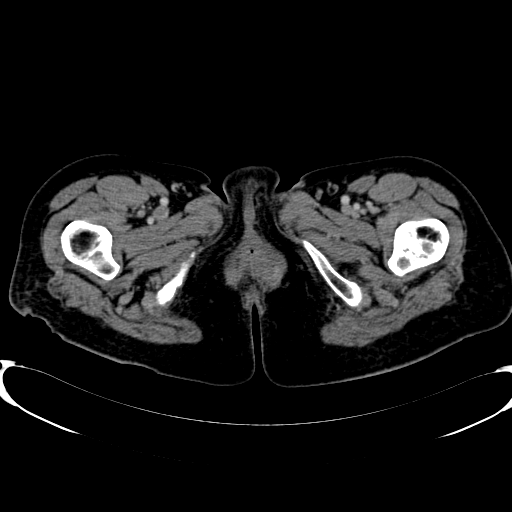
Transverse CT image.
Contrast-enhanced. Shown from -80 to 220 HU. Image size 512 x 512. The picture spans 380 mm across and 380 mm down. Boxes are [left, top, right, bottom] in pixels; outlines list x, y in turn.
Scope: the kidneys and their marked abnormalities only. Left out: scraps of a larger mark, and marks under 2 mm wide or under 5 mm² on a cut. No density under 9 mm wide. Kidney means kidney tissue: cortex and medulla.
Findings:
No kidney is on this slice, which lies about 21 cm below the level of the kidneys.